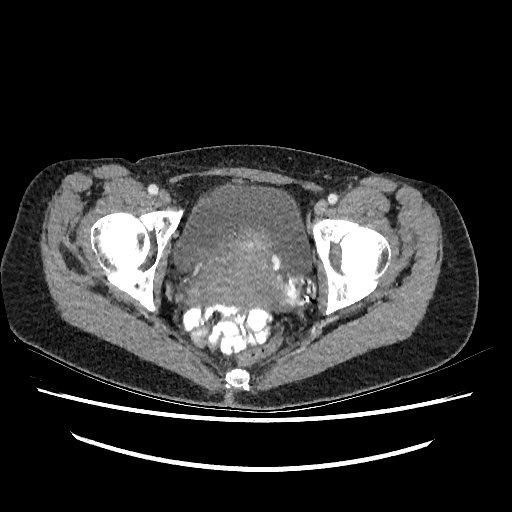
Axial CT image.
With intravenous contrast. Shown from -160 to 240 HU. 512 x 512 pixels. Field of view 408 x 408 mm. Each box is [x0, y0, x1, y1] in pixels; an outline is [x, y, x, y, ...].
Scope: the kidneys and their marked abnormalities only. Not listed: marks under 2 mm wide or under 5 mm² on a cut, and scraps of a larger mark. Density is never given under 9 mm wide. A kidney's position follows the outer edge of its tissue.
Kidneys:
No kidney is on this slice, which lies roughly 18 cm below the level of the kidneys.